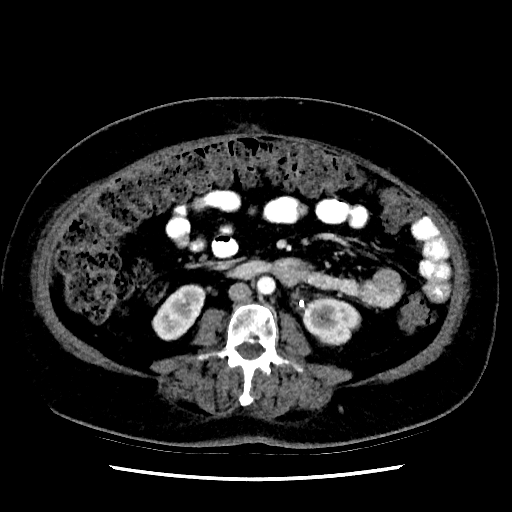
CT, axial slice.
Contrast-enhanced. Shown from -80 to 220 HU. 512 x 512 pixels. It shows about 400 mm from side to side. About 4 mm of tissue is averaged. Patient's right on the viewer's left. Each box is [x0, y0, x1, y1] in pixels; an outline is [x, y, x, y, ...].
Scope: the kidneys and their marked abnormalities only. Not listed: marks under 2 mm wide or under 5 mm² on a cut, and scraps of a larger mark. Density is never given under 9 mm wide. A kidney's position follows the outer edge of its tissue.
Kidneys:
Right kidney [152, 283, 207, 342], at the level of its lower pole. Left kidney [301, 296, 362, 346]; the slice crosses its lower pole.
No focal abnormality is marked in either kidney on this image.